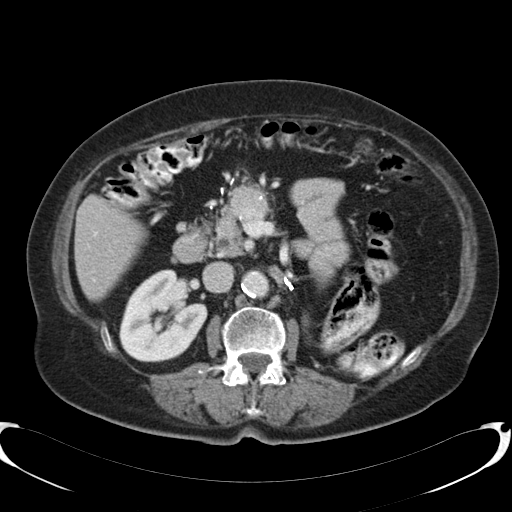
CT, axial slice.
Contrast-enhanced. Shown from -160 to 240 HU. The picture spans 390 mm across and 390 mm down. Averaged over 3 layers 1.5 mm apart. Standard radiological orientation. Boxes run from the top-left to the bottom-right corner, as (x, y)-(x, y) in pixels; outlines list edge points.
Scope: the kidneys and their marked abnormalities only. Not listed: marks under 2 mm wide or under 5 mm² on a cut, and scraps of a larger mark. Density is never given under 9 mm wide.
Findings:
Right kidney tissue: (119, 268)-(209, 363); the slice crosses its middle third. The left kidney is absent.
No focal abnormality is marked in the right kidney on this image.